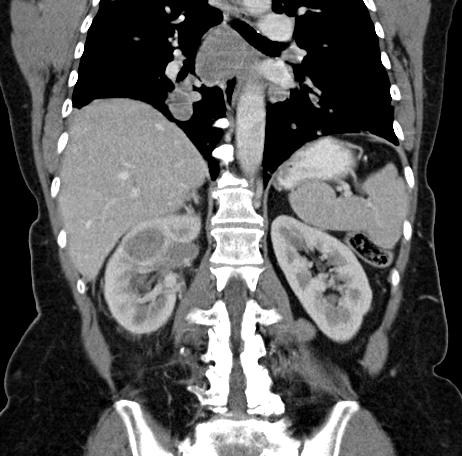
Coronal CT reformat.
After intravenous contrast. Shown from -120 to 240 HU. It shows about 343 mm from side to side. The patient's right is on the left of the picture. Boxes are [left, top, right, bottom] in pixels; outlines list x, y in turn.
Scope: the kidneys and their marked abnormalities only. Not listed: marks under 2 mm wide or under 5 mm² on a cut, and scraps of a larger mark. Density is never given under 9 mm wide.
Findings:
Right kidney tissue: outline [188, 213, 197, 216, 200, 221, 197, 237, 193, 245, 195, 254, 186, 262, 182, 276, 179, 281, 180, 289, 177, 294, 171, 315, 166, 323, 158, 331, 149, 335, 133, 335, 118, 323, 112, 315, 106, 300, 104, 293, 104, 280, 106, 270, 111, 263, 111, 258, 118, 249, 123, 237, 139, 223, 150, 219, 161, 219, 170, 216, 184, 215]. Left kidney tissue: outline [281, 215, 292, 216, 306, 225, 323, 231, 340, 240, 343, 243, 347, 244, 352, 252, 355, 254, 357, 260, 366, 273, 372, 292, 371, 306, 364, 317, 359, 330, 351, 339, 345, 342, 338, 342, 332, 340, 325, 335, 308, 314, 294, 293, 294, 291, 290, 287, 285, 275, 278, 264, 274, 252, 273, 243, 271, 240, 271, 225, 274, 219].
2.9 x 2.1 cm focal abnormality of the right kidney, lateral part, at [125, 226, 165, 261]; average density 65 HU, lower than the kidney tissue beside it (about 115 HU).
No focal abnormality is recorded in the left kidney on this cut.